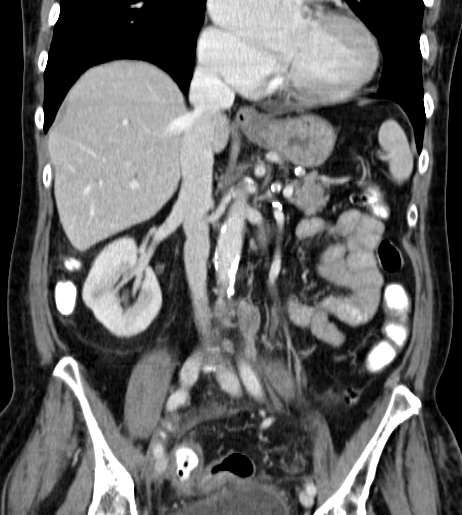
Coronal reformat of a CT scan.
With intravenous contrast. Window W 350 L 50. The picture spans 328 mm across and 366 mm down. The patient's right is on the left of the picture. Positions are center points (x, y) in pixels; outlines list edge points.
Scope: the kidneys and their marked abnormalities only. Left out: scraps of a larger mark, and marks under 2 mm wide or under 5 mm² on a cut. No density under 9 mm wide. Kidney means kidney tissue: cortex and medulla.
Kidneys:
Right kidney tissue: outline (123, 238) (135, 241) (137, 246) (138, 258) (143, 262) (149, 262) (149, 265) (153, 270) (158, 282) (162, 296) (161, 307) (149, 326) (142, 333) (132, 336) (120, 336) (110, 331) (102, 323) (101, 320) (95, 316) (94, 311) (89, 305) (83, 301) (83, 288) (88, 278) (88, 275) (92, 270) (94, 261) (105, 248) (115, 241). The left kidney is not seen on this cut.
No focal abnormality is recorded in the right kidney on this cut.